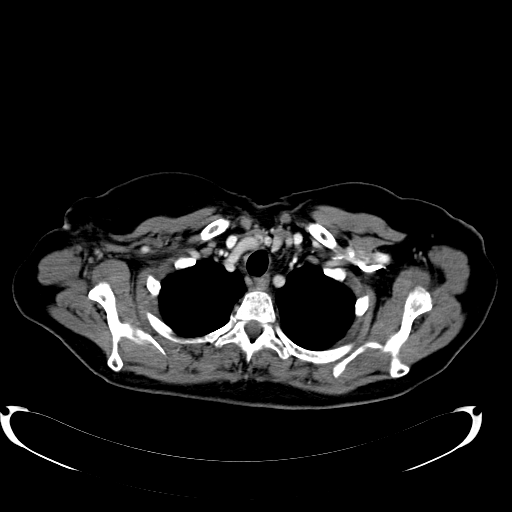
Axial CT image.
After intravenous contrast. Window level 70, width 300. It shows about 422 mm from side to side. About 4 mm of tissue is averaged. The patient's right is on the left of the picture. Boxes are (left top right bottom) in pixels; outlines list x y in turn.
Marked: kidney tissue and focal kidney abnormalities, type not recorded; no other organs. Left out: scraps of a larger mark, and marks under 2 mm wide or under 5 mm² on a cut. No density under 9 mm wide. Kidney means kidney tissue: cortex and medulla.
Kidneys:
The slice lies above the level of the kidneys, by roughly 21 cm; no kidney tissue is cut.